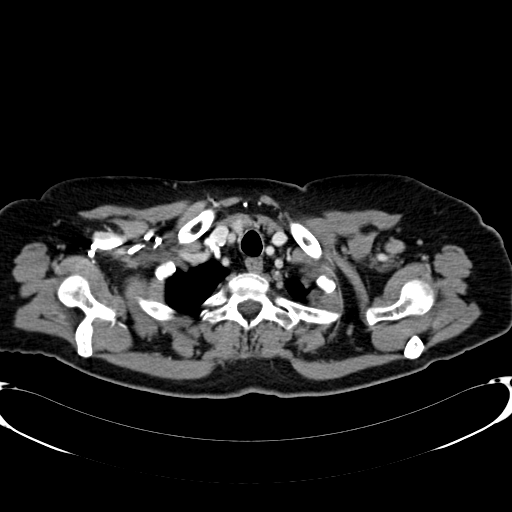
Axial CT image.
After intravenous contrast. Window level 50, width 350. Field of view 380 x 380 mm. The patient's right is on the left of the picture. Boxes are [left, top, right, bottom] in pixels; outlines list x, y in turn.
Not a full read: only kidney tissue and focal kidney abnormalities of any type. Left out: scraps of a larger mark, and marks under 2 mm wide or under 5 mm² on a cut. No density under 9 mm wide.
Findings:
No kidney is on this slice, which lies about 26 cm above the level of the kidney.